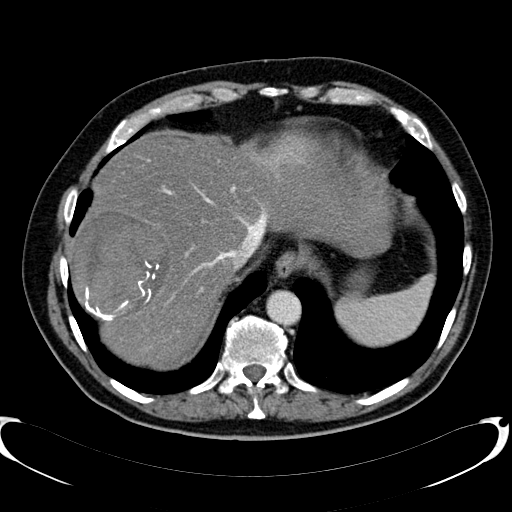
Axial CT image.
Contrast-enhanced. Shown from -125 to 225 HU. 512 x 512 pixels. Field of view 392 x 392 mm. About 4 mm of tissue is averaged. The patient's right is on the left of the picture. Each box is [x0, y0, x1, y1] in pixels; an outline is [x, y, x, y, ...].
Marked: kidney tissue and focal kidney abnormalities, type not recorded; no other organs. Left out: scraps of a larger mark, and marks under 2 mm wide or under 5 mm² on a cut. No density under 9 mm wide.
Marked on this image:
The slice lies above the level of the kidneys, by about 4 cm; no kidney tissue is cut.